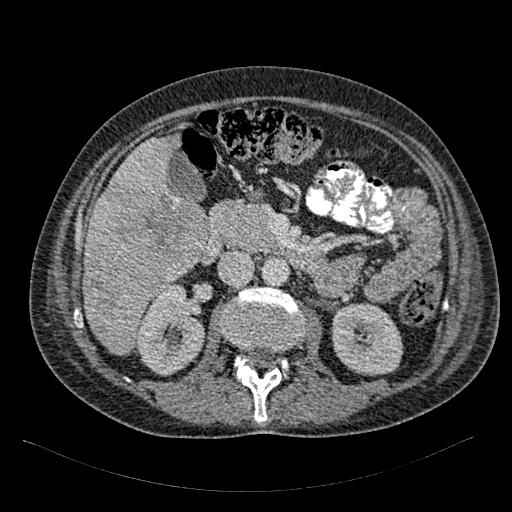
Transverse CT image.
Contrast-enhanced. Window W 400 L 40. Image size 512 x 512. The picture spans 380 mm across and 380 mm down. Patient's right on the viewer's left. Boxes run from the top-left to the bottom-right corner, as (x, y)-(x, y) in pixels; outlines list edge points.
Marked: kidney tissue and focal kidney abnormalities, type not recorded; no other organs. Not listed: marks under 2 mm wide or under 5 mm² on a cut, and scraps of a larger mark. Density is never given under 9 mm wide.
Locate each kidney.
Right kidney tissue: outline (170, 286) (176, 286) (180, 289) (184, 289) (185, 304) (183, 305) (183, 306) (185, 309) (185, 316) (196, 319) (204, 328) (204, 343) (199, 353) (187, 365) (176, 372) (169, 374) (168, 376) (164, 376) (155, 373) (143, 362) (140, 354) (140, 330) (152, 304) (162, 292). Left kidney tissue: outline (351, 305) (368, 305) (379, 307) (386, 315) (389, 315) (397, 325) (403, 339) (404, 354) (400, 367) (393, 373) (386, 375) (361, 375) (354, 372) (352, 369) (349, 369) (338, 360) (337, 353) (334, 347) (334, 334) (332, 329) (333, 320) (335, 320) (335, 317) (338, 314) (338, 312) (343, 310) (344, 307); the slice crosses its lower third.
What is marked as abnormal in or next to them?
No focal abnormality is marked in either kidney on this image.